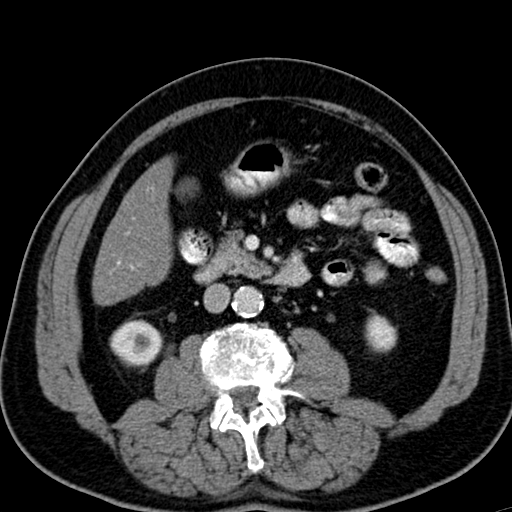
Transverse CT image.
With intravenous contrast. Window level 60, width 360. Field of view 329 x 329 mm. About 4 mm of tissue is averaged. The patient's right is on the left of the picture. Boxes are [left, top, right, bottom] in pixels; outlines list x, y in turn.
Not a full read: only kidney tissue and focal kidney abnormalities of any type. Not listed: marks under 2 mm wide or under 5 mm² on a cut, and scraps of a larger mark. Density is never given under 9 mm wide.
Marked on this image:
Right kidney [110, 320, 164, 367]; the slice crosses its lower pole. The left renal parenchyma is at [365, 315, 398, 353], at the level of its lower pole.
| Finding | Site and notes | Size | Density | Location |
|---|---|---|---|---|
| abnormality, right kidney | seen only at its margin on this cut | - | - | [132, 332, 152, 353] |
| abnormality, right kidney | medial part | 10 x 8 mm | - | [162, 343, 176, 359] |